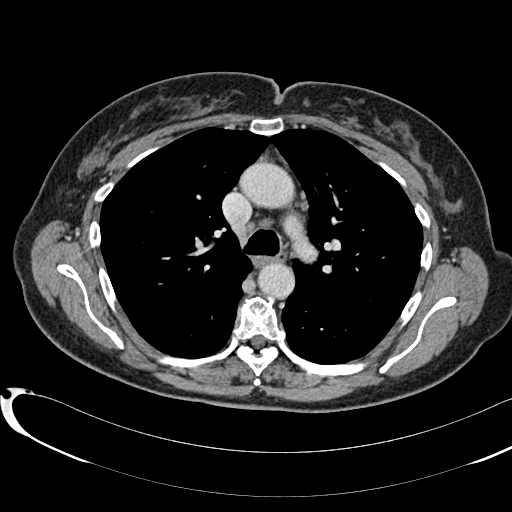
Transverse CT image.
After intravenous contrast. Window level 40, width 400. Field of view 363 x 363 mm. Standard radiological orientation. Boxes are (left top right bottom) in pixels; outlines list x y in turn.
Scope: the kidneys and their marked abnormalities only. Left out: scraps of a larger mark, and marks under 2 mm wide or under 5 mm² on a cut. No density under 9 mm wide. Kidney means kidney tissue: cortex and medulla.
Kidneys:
The slice lies above the level of the kidneys, by about 17 cm; no kidney tissue is cut.